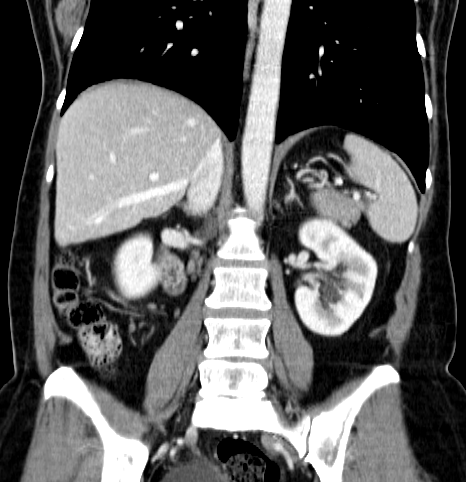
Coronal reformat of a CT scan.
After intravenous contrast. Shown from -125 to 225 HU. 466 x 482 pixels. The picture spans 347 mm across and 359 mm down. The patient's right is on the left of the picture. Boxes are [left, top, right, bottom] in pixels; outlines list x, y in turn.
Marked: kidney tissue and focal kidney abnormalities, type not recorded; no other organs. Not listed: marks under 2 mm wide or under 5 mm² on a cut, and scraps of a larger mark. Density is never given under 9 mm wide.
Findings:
The right renal parenchyma is at [114, 234, 160, 299]. The left renal parenchyma is at [293, 217, 379, 339].
No focal abnormality is marked in either kidney on this image.